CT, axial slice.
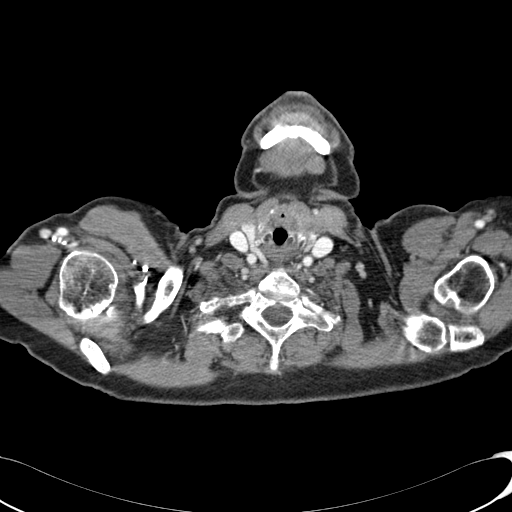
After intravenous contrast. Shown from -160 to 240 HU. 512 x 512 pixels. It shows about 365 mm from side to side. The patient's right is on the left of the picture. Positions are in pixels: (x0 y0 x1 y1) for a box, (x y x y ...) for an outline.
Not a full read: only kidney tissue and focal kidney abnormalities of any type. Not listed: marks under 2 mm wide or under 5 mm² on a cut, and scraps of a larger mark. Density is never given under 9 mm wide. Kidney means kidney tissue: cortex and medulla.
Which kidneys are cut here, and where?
No kidney is on this slice, which lies roughly 25 cm above the level of the kidneys.
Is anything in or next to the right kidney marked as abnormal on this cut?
No.
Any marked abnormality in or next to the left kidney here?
No.